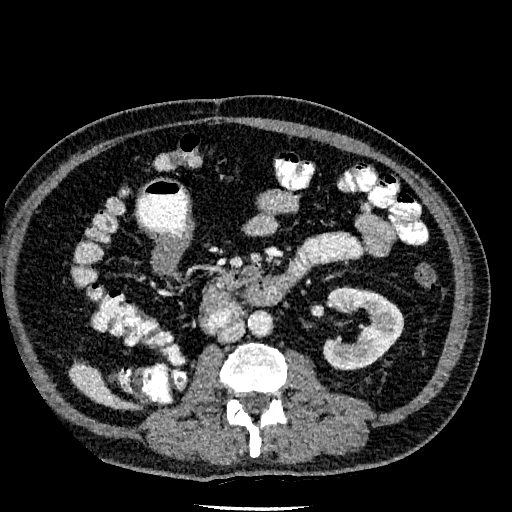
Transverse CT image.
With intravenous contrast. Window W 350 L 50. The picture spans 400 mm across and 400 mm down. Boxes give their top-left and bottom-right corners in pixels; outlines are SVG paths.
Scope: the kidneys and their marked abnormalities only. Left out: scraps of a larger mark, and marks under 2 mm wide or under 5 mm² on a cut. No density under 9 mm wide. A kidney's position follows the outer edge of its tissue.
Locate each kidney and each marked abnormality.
The right renal fossa holds no kidney. Left kidney x1=322 y1=287 x2=405 y2=370.
No focal abnormality is marked in the left kidney on this image.